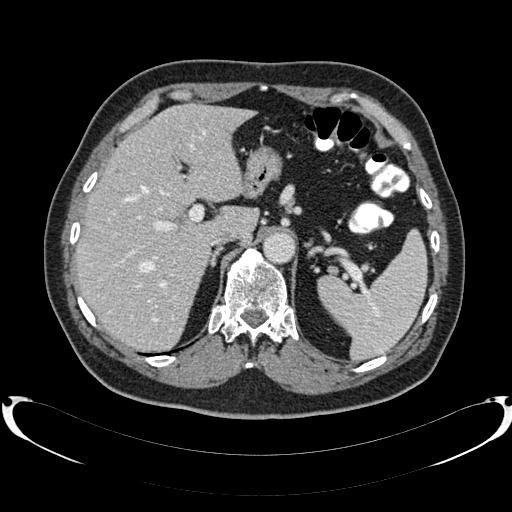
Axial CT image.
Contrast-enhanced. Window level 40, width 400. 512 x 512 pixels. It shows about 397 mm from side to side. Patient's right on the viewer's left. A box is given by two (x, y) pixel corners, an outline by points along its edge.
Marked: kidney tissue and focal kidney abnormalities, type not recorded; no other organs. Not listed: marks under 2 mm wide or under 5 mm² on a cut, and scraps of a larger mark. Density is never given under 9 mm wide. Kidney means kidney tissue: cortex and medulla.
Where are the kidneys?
This slice is less than 3 cm above the level of the kidneys and shows no kidney.
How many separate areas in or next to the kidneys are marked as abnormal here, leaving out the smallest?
None.